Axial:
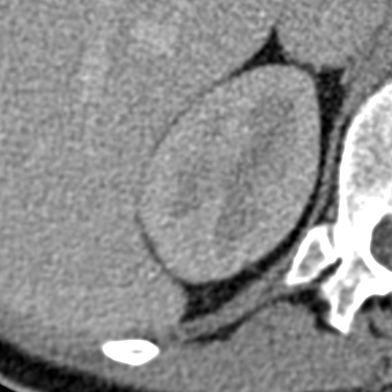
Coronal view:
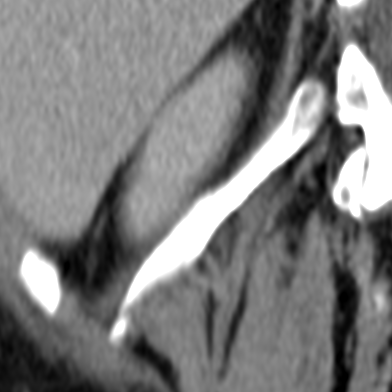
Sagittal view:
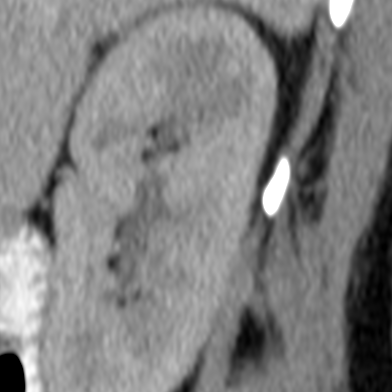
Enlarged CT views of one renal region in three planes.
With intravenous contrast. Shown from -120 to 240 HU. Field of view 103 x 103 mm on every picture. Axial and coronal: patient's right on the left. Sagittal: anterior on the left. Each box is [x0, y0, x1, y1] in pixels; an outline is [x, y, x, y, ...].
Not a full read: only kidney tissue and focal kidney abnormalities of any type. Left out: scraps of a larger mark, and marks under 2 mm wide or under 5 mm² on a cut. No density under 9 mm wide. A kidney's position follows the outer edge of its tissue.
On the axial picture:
Right kidney tissue: outline [267, 66, 297, 68, 303, 76, 310, 77, 310, 80, 315, 82, 318, 104, 321, 107, 321, 159, 318, 162, 318, 178, 313, 194, 299, 216, 281, 234, 280, 238, 263, 255, 240, 267, 242, 273, 230, 274, 223, 279, 204, 279, 202, 281, 177, 274, 164, 262, 145, 229, 145, 224, 140, 216, 140, 208, 137, 205, 137, 188, 140, 185, 140, 180, 156, 153, 161, 150, 164, 140, 175, 128, 175, 123, 179, 122, 183, 115, 187, 114, 191, 107, 202, 99, 202, 96, 214, 92, 219, 85, 232, 82, 237, 76, 244, 76, 252, 73, 255, 68], cut through its upper third.
No focal lesion is recorded in the right kidney on this cut.
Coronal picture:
Right kidney tissue: outline [227, 59, 243, 65, 247, 68, 248, 75, 233, 127, 231, 143, 221, 162, 194, 201, 166, 227, 147, 238, 128, 237, 125, 211, 143, 143, 166, 116, 173, 102, 195, 88, 212, 68].
No focal abnormality is marked in the right kidney on this image.
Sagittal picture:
Right kidney tissue: outline [184, 10, 212, 10, 233, 17, 260, 43, 275, 67, 276, 99, 270, 144, 255, 195, 248, 239, 230, 276, 223, 311, 210, 337, 198, 352, 187, 377, 172, 391, 46, 391, 41, 381, 41, 348, 58, 259, 55, 196, 64, 186, 71, 166, 74, 135, 81, 103, 95, 71, 122, 39, 165, 16].
No focal lesion is recorded in the right kidney on this cut.